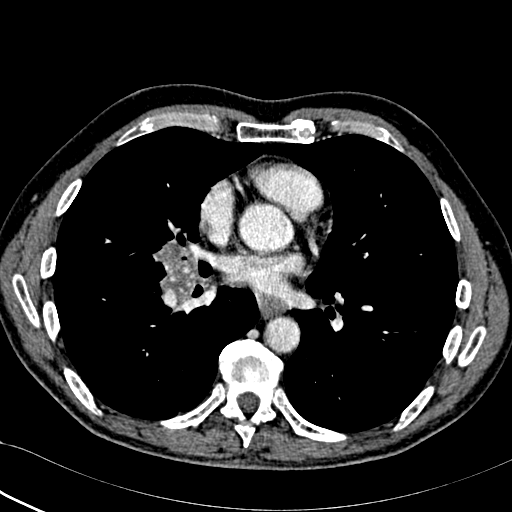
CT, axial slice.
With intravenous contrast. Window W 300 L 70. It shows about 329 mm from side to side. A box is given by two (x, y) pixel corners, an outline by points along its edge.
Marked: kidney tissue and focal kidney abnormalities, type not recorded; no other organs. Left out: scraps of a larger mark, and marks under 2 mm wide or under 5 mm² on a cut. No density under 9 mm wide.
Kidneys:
The slice lies above the level of the kidney, by about 12 cm; no kidney tissue is cut.